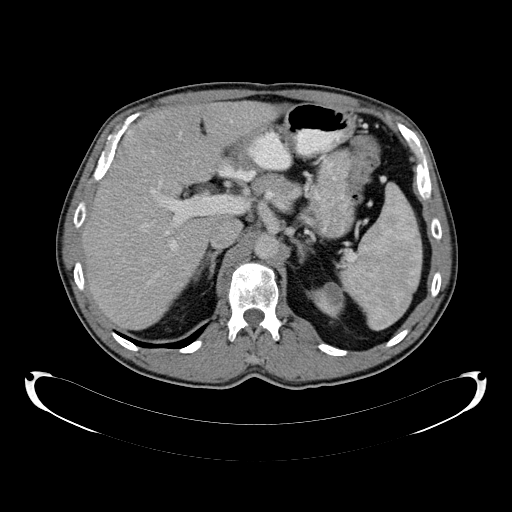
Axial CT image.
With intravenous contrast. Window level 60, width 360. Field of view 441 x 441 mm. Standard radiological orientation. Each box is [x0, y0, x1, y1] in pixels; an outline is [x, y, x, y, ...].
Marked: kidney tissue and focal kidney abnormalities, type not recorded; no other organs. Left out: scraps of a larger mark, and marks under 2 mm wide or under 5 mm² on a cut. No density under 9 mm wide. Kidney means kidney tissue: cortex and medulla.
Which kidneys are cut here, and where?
This cut lies at the very end of the right kidney. Left kidney tissue: outline [326, 283, 327, 285, 324, 288, 324, 291, 329, 302, 333, 305, 337, 305, 341, 301, 344, 301, 342, 311, 337, 318, 332, 318, 327, 314, 322, 312, 316, 306, 312, 299, 312, 292], at the level of its upper pole.
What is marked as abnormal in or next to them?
Focal lesion of the left kidney, 20 mm, outline [328, 283, 336, 284, 339, 286, 340, 289, 343, 292, 342, 301, 338, 305, 330, 304, 326, 298, 324, 287]; about 40 HU inside, lower than the kidney tissue beside it (about 85 HU).